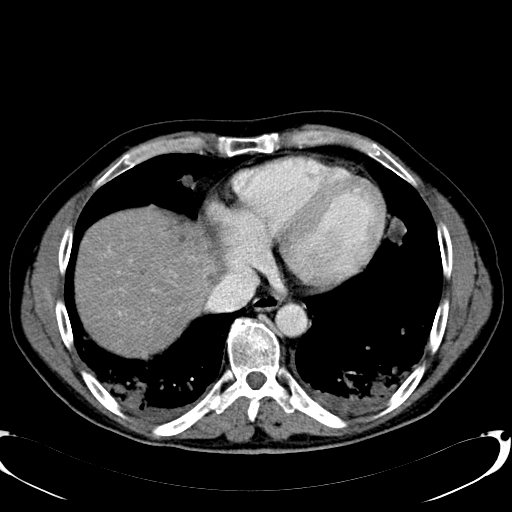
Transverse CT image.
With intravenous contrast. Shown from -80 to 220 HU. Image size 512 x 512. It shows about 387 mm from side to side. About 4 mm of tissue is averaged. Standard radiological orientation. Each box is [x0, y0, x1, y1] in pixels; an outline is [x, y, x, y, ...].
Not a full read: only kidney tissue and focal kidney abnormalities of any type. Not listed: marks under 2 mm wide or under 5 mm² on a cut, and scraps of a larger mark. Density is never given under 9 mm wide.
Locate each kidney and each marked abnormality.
This slice is about 6 cm above the level of the kidney and shows no kidney.